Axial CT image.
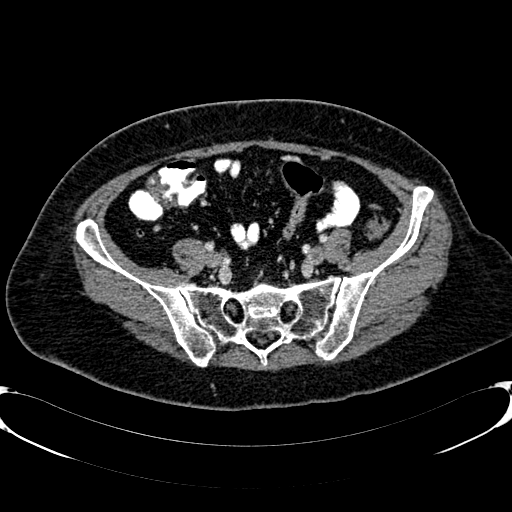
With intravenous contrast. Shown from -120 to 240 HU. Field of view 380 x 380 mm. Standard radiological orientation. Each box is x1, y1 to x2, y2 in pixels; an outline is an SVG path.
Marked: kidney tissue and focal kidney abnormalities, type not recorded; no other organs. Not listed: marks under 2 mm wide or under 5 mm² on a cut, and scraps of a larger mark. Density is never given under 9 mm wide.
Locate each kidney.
No kidney is on this slice, which lies roughly 6 cm below the level of the kidney.
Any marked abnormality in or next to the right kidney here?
No.
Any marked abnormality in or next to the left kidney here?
No.